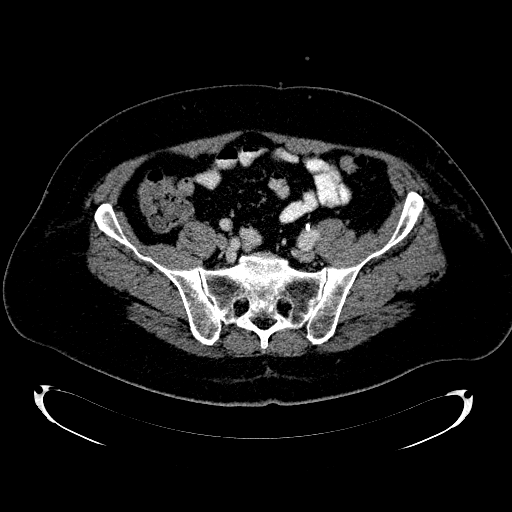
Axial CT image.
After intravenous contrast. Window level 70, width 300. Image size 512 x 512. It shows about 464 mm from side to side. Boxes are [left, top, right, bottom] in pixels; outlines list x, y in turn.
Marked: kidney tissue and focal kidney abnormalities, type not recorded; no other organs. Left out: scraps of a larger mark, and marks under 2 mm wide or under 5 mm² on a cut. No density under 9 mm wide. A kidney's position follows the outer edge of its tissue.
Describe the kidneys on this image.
This slice is roughly 9 cm below the level of the kidneys and shows no kidney.